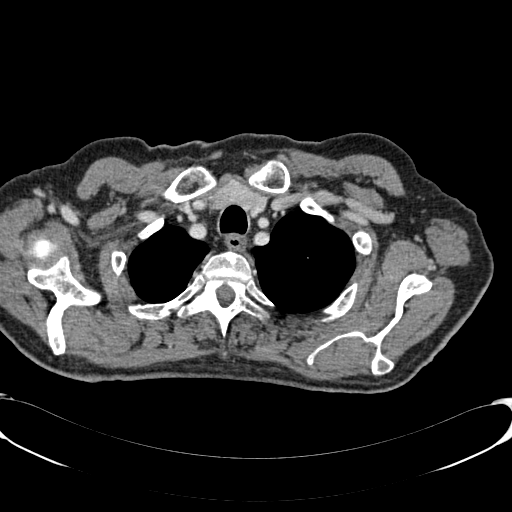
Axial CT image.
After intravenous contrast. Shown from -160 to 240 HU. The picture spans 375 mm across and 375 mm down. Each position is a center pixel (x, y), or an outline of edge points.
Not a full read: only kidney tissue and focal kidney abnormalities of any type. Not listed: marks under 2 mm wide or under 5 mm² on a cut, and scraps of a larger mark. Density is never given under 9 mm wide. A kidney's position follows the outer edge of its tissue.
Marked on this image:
This slice is about 25 cm above the level of the kidneys and shows no kidney.